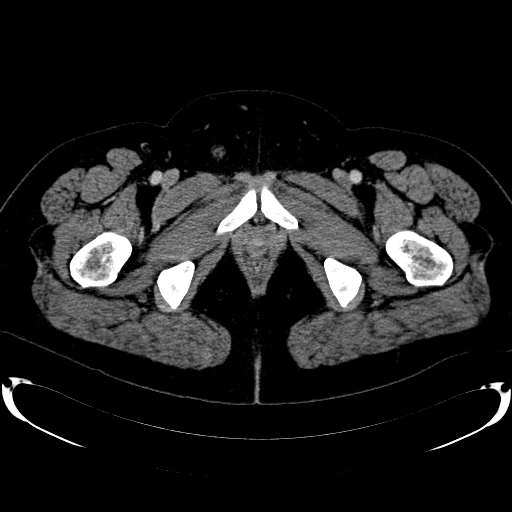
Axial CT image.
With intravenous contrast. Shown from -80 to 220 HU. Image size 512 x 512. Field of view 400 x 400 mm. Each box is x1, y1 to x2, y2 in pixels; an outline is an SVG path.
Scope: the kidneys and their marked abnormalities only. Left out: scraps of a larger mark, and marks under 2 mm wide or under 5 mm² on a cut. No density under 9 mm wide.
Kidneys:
No kidney is on this slice, which lies roughly 23 cm below the level of the kidneys.